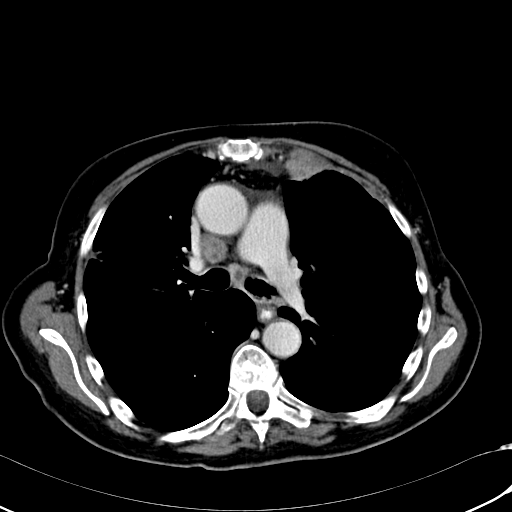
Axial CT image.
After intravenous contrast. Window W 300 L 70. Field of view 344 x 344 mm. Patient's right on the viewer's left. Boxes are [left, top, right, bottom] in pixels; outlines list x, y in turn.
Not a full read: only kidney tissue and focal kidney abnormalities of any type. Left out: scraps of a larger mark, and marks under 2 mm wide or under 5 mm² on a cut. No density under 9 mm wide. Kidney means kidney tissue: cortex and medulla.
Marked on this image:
The slice lies above the level of the kidneys, by about 14 cm; no kidney tissue is cut.